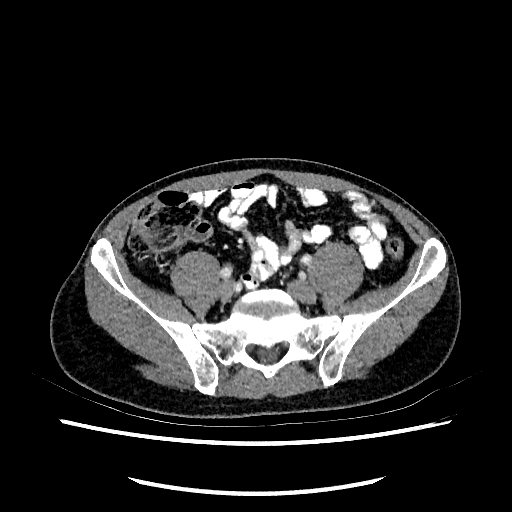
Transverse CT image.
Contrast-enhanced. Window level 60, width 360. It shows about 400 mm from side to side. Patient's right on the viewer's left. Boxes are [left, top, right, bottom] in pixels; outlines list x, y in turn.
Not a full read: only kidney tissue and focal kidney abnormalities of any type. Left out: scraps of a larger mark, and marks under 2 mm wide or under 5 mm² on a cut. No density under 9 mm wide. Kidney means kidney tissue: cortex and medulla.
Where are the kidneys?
No kidney is on this slice, which lies roughly 8 cm below the level of the kidneys.
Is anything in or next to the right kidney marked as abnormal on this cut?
No.
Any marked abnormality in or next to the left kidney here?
No.